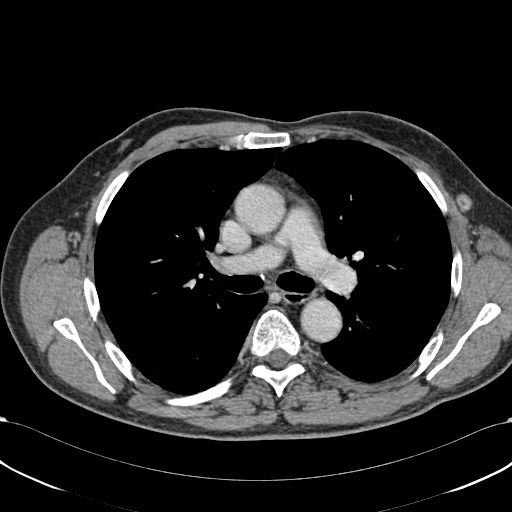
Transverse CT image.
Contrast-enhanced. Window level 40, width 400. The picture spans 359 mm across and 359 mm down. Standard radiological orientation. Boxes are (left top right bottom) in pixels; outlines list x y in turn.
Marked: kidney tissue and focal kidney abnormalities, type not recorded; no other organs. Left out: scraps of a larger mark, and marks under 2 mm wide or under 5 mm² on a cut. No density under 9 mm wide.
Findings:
This slice is roughly 18 cm above the level of the kidneys and shows no kidney.